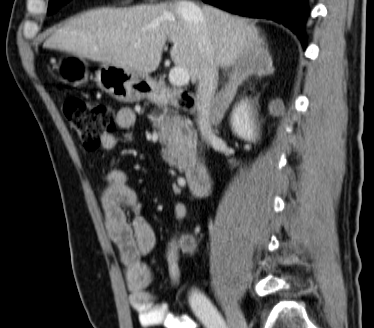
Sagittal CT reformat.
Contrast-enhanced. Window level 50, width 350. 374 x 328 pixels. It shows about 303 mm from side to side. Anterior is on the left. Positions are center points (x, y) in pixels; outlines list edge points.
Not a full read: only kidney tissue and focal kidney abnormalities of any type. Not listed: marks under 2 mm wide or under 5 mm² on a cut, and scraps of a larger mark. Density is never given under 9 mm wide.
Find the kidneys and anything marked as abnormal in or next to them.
Right kidney tissue: outline (248, 99) (251, 101) (252, 110) (255, 115) (255, 123) (257, 129) (257, 140) (255, 141) (243, 140) (236, 134) (231, 124) (231, 116) (233, 110) (243, 100).
The right kidney shows no marked abnormality here.